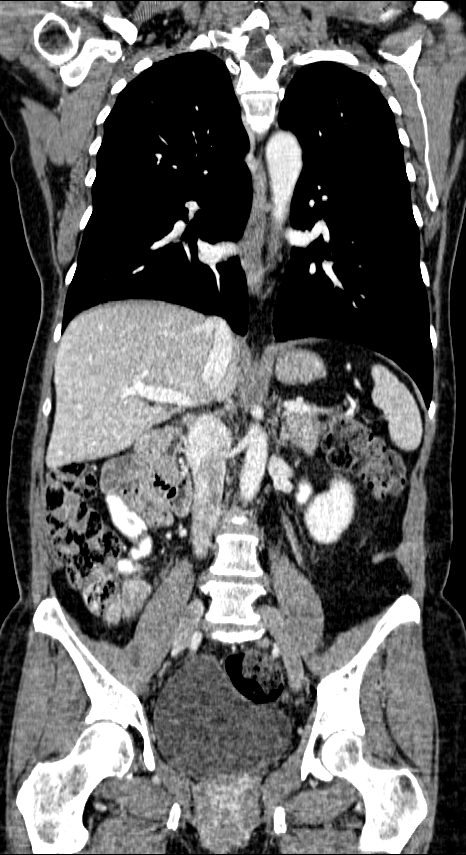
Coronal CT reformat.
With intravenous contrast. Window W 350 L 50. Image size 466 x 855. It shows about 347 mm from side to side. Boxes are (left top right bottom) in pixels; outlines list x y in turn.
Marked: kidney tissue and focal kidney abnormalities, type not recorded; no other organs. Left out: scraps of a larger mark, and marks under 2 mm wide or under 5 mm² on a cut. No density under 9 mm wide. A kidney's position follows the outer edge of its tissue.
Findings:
No right kidney on this image. Left kidney tissue: outline (333 474 339 474 349 480 352 484 356 490 357 506 354 512 354 518 352 522 338 542 333 542 331 544 322 544 311 538 306 530 303 517 309 502 321 492 326 492 329 489 330 478).
No focal abnormality is marked in the left kidney on this image.